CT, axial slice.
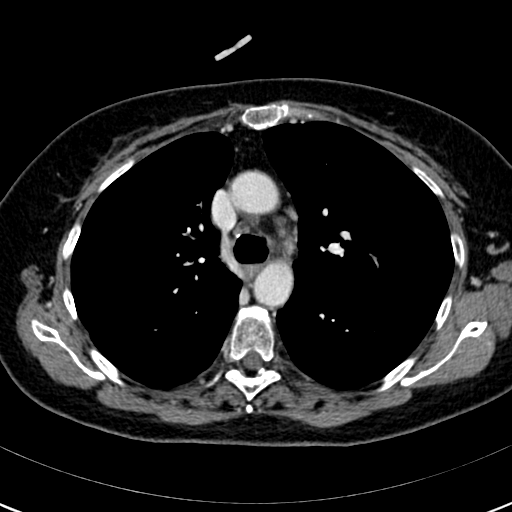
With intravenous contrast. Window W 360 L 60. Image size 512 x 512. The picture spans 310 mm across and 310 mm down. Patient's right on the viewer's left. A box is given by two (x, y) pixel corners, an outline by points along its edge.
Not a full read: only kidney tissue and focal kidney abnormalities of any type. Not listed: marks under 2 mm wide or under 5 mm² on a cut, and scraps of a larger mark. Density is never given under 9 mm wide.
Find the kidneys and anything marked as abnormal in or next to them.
The slice lies above the level of the kidneys, by roughly 16 cm; no kidney tissue is cut.